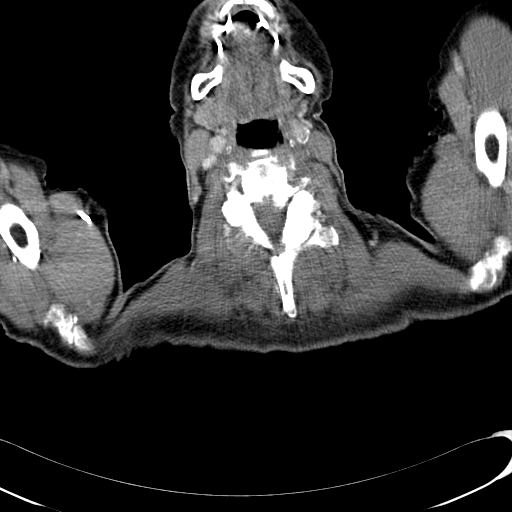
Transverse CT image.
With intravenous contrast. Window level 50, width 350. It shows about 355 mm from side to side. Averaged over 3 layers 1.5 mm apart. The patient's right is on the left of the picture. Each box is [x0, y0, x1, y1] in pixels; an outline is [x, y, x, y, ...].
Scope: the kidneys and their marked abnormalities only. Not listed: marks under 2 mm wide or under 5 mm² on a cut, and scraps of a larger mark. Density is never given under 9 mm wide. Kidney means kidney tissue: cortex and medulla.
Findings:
The slice lies above the level of the kidneys, by about 29 cm; no kidney tissue is cut.